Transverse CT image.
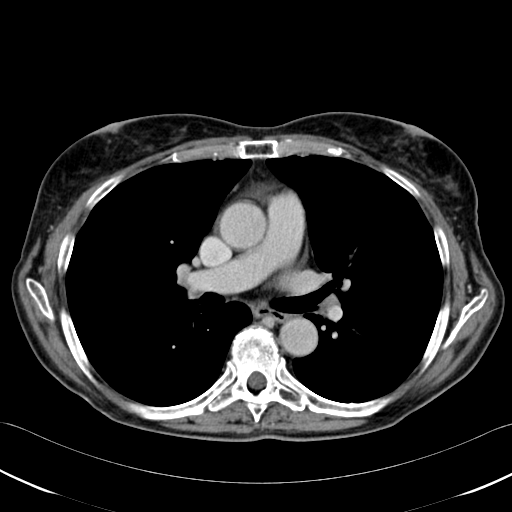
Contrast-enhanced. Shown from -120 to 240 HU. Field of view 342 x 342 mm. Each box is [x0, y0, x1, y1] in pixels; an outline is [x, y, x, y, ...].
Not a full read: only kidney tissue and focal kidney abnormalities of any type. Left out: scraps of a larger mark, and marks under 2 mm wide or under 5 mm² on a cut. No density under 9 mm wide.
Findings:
No kidney is on this slice, which lies about 15 cm above the level of the kidneys.